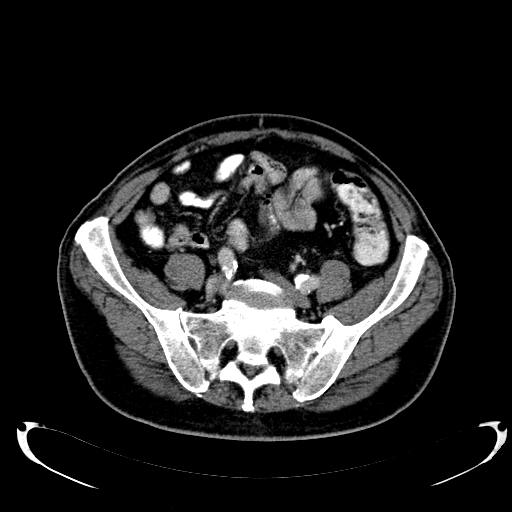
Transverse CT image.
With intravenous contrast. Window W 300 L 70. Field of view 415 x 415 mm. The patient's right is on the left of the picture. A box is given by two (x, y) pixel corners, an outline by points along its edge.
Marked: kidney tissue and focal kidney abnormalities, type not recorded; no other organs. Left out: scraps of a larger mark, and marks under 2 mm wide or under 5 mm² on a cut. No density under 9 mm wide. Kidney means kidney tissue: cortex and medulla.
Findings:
No kidney is on this slice, which lies about 6 cm below the level of the kidneys.